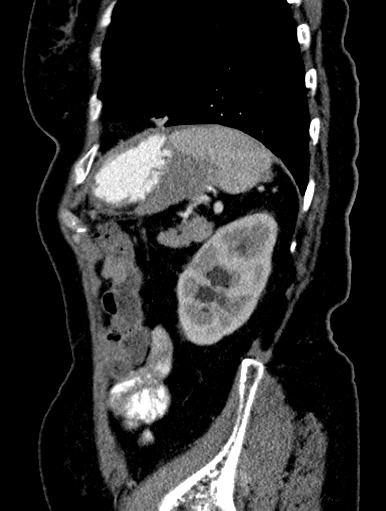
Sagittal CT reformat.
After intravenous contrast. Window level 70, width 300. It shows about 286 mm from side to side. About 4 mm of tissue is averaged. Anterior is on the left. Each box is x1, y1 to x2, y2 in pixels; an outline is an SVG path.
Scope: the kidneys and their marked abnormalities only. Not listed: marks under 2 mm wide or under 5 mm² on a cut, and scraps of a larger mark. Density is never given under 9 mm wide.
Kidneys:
Left kidney tissue: outline M257 213H267L271 215L277 224V237L273 248L272 263L266 288L249 318L239 328L232 333L223 336L216 343L198 345L190 339L186 331L180 324L179 306L177 299V282L180 279L182 272L190 263L198 249L211 239L220 228L229 223L235 222L244 216Z.
No focal lesion is recorded in the left kidney on this cut.